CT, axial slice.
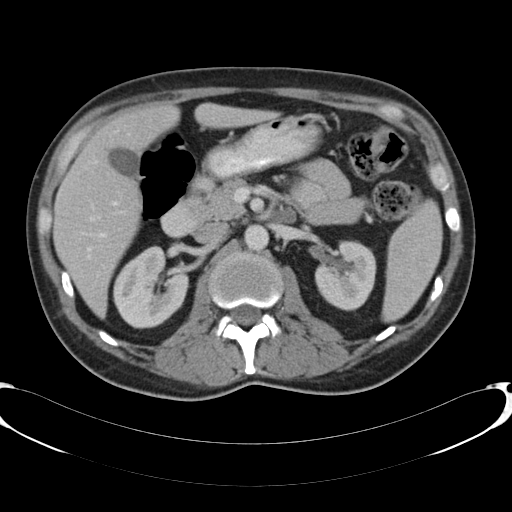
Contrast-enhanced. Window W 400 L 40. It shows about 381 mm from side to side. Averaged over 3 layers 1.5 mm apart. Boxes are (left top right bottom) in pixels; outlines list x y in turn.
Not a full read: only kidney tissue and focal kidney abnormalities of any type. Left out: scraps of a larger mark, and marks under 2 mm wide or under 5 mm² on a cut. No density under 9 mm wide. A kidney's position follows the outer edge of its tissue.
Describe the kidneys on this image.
The right renal parenchyma is at (112 245 190 330), cut through its mid portion. The left renal parenchyma is at (312 239 378 312); the slice crosses its mid portion.
No focal abnormality is marked in either kidney on this image.